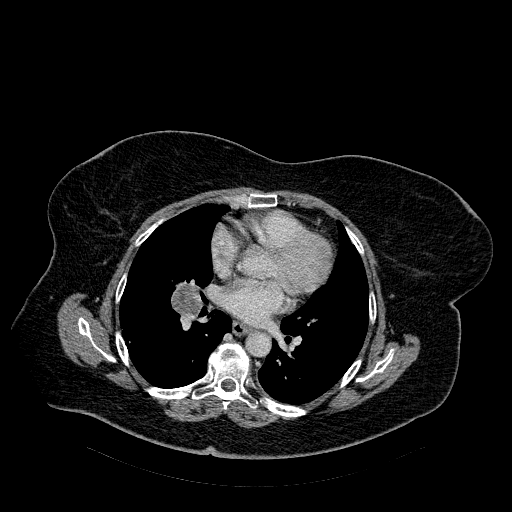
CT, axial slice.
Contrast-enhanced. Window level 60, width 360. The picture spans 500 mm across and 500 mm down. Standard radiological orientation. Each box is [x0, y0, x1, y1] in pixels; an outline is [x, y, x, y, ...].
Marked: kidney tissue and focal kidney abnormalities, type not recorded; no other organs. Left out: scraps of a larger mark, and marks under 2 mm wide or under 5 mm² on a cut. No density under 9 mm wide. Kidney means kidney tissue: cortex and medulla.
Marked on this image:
This slice is roughly 13 cm above the level of the kidneys and shows no kidney.